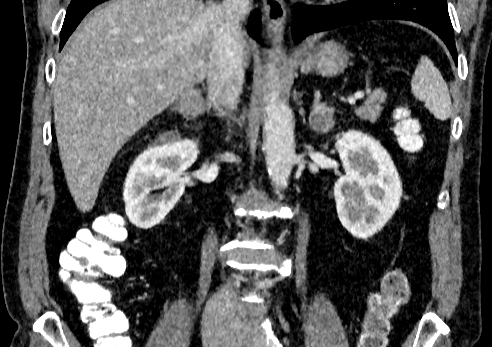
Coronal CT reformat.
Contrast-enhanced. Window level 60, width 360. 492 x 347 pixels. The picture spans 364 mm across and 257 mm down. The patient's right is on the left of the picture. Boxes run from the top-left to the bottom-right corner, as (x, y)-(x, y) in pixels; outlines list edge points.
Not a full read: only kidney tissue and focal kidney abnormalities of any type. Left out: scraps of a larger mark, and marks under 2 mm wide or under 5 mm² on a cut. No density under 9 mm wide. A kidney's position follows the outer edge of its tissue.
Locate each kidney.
Right kidney (121, 139)-(201, 231). The left renal parenchyma is at (332, 128)-(405, 242).
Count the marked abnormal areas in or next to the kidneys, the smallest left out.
Two.
Smaller part of the mass next to the right kidney, 22 x 9 mm, at (149, 131)-(180, 148); average density 50 HU, hypodense to the adjacent parenchyma (190 HU).
22 x 18 mm mass next to the right kidney, at (176, 90)-(206, 116); probably adrenal; attenuation near 75 HU.